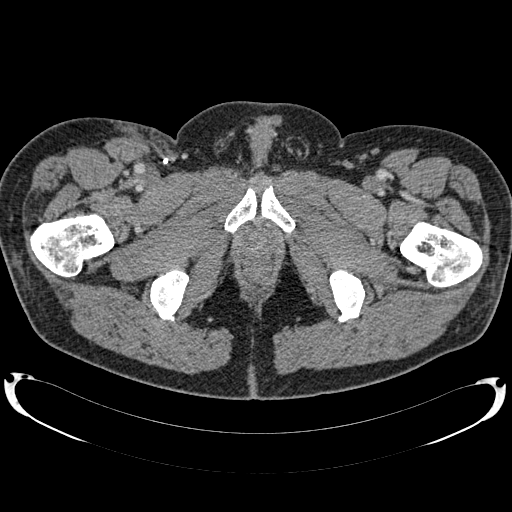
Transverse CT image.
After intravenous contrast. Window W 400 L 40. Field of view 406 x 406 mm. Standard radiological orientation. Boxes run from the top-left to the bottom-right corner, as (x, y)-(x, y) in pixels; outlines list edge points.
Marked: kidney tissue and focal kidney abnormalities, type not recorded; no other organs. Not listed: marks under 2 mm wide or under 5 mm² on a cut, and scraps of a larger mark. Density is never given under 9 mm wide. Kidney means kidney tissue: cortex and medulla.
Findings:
This slice is roughly 22 cm below the level of the kidneys and shows no kidney.